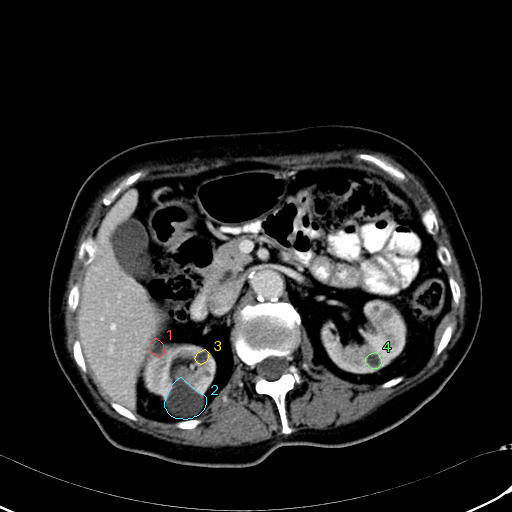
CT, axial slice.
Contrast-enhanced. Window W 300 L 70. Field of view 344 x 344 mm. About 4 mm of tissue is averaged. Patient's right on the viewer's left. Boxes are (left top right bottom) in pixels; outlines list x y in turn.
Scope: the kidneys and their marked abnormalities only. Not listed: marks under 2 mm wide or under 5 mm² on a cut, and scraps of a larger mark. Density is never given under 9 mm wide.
Right kidney tissue: outline (164 344 190 345 203 349 204 351 199 354 196 358 201 363 206 360 208 353 211 355 214 361 216 362 216 373 214 375 214 380 205 391 204 396 195 392 181 379 179 380 173 386 173 389 166 402 163 401 163 398 160 395 155 394 148 389 145 381 146 363 151 353 154 355 157 354 159 356 163 353 163 350 165 349), at the level of its upper third. Left kidney tissue: (320 298 408 375), cut through its middle third.
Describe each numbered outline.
1. 1.1 x 0.8 cm focal abnormality of the right kidney, anterolateral part.
2. 2.7 x 2.6 cm focal abnormality of the right kidney, posterior part, average density 10 HU, near water density.
3. The right kidney has a focal abnormality of 0.8 x 0.6 cm, anteromedial part.
4. Focal abnormality of the left kidney, posterior part, 0.9 x 0.9 cm.
Marked but not outlined on the picture:
Focal abnormality of the left kidney, at (372 305 380 313); under 5 mm on this cut.
Focal abnormality of the left kidney, at (384 310 391 318); only its edge is cut here.